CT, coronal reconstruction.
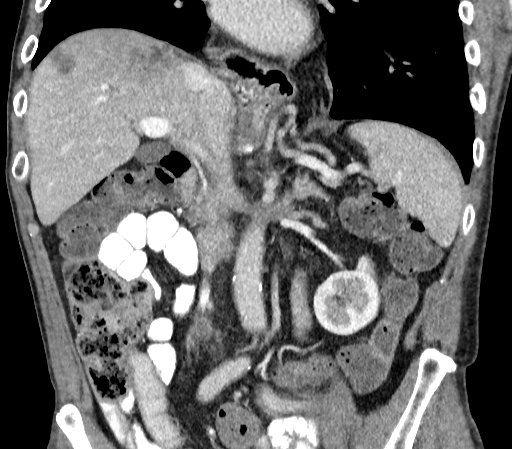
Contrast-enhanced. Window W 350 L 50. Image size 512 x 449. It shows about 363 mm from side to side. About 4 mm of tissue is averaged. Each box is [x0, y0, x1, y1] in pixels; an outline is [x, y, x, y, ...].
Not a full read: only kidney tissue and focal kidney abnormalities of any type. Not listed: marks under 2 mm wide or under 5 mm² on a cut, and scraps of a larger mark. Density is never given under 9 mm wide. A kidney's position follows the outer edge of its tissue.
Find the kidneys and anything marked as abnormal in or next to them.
The right kidney is not seen on this cut. The left renal parenchyma is at [312, 256, 381, 338].
No abnormality is recorded in the left kidney on this cut.